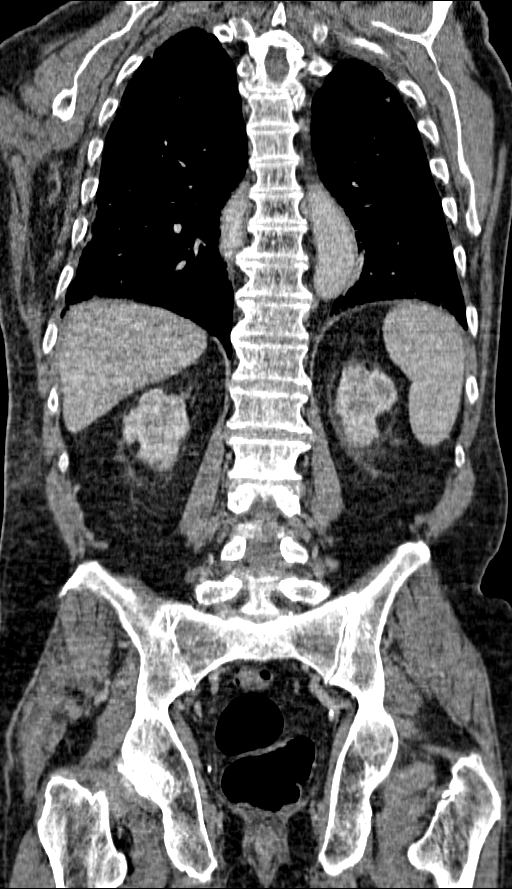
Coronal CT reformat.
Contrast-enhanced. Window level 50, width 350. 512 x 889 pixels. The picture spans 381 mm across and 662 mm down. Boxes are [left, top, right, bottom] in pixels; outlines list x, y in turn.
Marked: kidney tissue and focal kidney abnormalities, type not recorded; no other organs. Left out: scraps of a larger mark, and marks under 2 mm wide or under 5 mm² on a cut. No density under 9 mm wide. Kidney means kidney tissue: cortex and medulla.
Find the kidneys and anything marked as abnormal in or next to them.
Right kidney tissue: [120, 385, 192, 474]. Left kidney tissue: [334, 363, 399, 447].
No focal abnormality is marked in either kidney on this image.